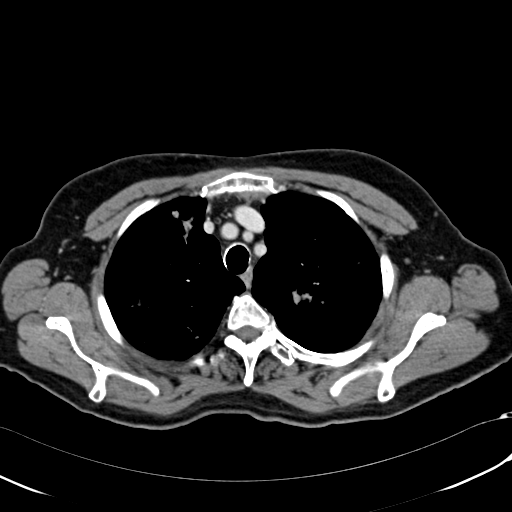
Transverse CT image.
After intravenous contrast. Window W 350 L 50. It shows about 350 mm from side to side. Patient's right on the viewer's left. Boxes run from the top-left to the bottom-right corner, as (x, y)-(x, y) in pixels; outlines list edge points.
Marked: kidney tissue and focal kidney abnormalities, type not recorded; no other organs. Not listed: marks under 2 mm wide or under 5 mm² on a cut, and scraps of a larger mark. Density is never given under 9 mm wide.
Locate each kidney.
This slice is about 22 cm above the level of the kidneys and shows no kidney.
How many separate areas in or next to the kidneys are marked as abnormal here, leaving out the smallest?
None.